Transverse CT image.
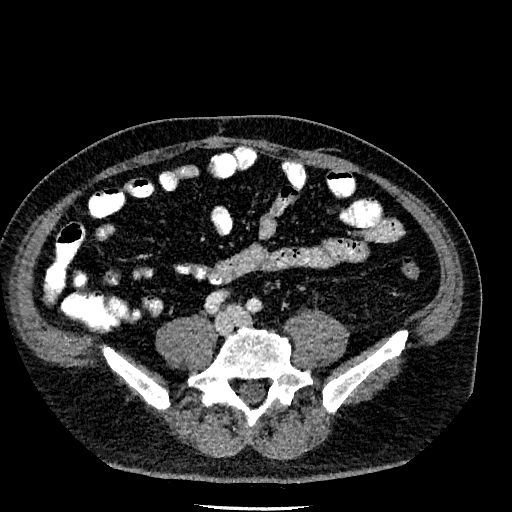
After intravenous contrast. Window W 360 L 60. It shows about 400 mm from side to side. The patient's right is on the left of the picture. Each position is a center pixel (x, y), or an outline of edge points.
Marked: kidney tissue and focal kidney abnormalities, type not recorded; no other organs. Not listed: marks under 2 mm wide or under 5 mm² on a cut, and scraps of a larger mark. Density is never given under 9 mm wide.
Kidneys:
This slice is about 3 cm below the level of the kidney and shows no kidney.